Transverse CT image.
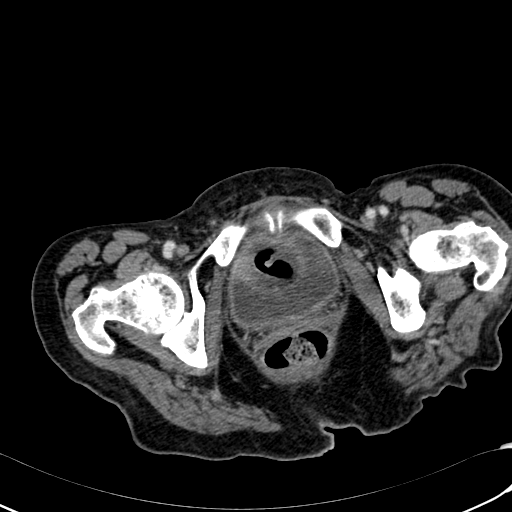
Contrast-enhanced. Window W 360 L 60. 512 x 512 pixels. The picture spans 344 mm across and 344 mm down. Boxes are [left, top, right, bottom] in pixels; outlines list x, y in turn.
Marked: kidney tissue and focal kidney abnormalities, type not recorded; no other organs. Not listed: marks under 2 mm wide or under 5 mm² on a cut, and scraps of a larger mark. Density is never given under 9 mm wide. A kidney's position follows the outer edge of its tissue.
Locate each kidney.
No kidney is on this slice, which lies roughly 18 cm below the level of the kidneys.
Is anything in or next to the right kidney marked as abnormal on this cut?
No.
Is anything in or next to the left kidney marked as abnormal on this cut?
No.